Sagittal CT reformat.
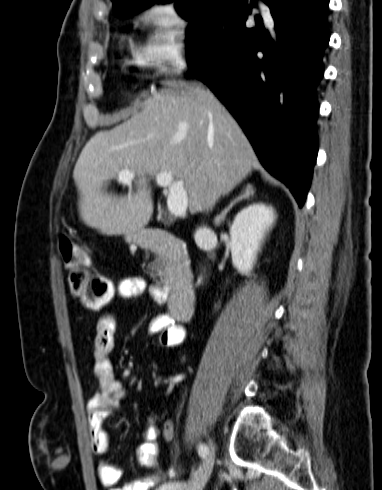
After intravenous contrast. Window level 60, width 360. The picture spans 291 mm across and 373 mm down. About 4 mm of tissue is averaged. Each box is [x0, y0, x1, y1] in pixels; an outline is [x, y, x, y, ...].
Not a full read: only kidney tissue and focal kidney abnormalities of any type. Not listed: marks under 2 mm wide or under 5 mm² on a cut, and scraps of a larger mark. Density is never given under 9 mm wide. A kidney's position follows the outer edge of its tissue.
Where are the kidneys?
Right kidney tissue: outline [255, 204, 262, 204, 271, 207, 275, 211, 276, 220, 275, 224, 267, 234, 259, 250, 252, 271, 249, 274, 243, 275, 237, 270, 233, 263, 230, 249, 230, 231, 231, 226, 239, 213, 247, 207].
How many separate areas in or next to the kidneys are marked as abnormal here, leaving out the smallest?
None to list on this cut.